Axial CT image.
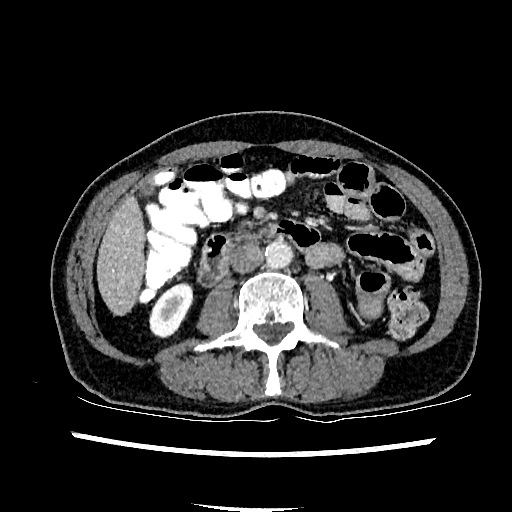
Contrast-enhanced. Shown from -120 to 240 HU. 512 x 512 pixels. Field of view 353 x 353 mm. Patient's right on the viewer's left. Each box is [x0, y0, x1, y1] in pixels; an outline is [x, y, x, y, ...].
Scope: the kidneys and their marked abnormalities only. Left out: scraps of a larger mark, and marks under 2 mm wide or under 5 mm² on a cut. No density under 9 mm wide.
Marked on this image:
The right renal parenchyma is at [147, 281, 195, 338], at the level of its lower pole. The left kidney is not seen on this cut.
No focal abnormality is marked in the right kidney on this image.